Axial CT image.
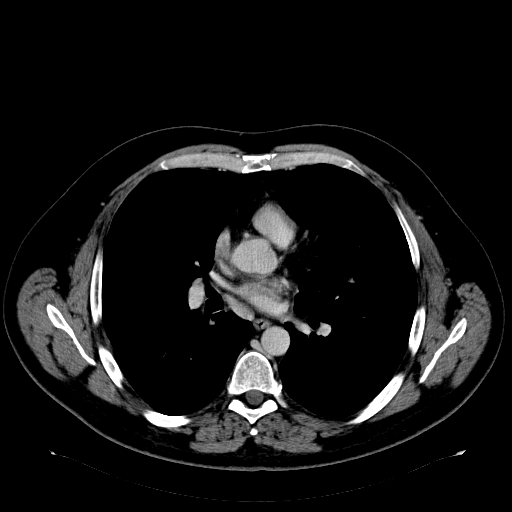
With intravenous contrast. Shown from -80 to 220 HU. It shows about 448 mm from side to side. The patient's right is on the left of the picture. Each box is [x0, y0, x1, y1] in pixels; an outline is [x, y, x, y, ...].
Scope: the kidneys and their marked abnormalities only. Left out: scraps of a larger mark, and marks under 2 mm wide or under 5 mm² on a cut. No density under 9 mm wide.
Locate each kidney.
No kidney is on this slice, which lies about 14 cm above the level of the kidneys.
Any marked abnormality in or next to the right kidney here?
No.
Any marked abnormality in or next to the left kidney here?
No.